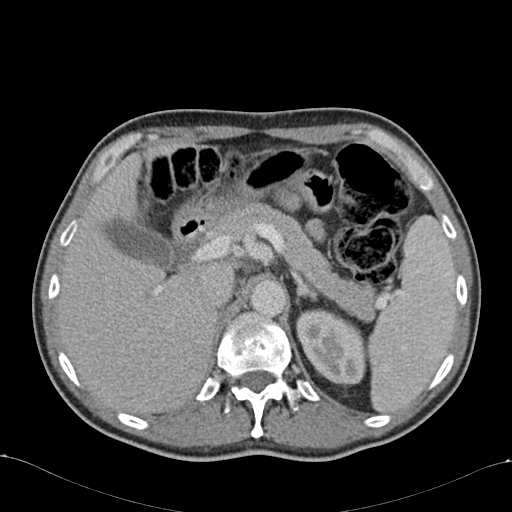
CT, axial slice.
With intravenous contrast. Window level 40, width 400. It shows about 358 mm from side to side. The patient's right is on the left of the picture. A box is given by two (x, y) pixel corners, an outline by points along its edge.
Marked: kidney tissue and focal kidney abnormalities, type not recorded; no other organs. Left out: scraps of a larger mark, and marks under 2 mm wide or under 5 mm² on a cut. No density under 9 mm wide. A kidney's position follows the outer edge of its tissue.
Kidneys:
The right kidney is not seen on this cut. Left kidney tissue: (294, 308)-(367, 387); the slice crosses its upper third.
The left kidney shows no marked focal lesion here.